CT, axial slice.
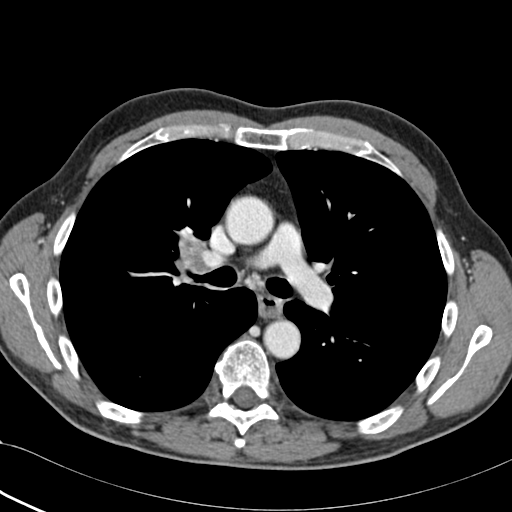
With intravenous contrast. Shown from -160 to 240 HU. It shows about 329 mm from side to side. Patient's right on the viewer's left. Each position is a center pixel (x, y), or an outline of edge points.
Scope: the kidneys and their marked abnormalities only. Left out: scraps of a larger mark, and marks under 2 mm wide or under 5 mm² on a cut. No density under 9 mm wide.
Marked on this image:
No kidney is on this slice, which lies roughly 16 cm above the level of the kidney.